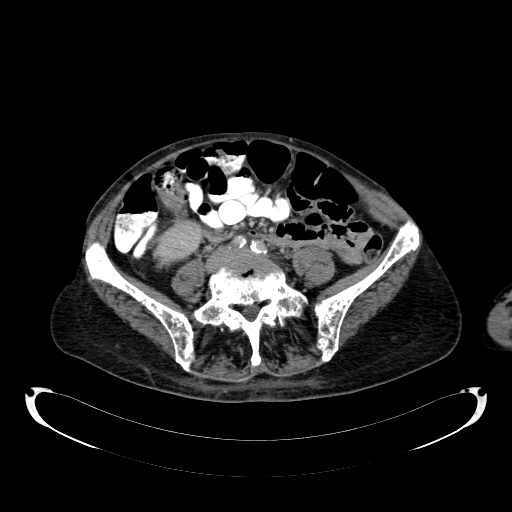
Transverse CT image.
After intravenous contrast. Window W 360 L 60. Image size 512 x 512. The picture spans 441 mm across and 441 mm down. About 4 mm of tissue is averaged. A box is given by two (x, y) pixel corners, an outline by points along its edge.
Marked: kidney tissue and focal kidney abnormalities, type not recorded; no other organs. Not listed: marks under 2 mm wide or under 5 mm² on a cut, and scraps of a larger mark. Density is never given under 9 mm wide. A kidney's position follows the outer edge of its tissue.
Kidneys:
Right kidney tissue: (151, 219)-(204, 269). The left kidney is not seen on this cut.
No focal abnormality is marked in the right kidney on this image.